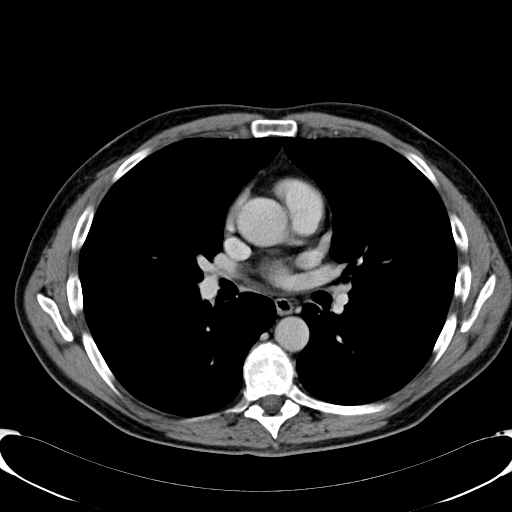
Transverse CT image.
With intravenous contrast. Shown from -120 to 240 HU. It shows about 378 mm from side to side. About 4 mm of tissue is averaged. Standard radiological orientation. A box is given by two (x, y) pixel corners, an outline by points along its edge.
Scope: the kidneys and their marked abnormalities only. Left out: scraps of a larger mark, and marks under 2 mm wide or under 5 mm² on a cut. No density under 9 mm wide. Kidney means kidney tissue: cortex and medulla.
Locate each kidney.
No kidney is on this slice, which lies roughly 15 cm above the level of the kidney.
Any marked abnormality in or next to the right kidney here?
No.
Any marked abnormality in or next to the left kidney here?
No.